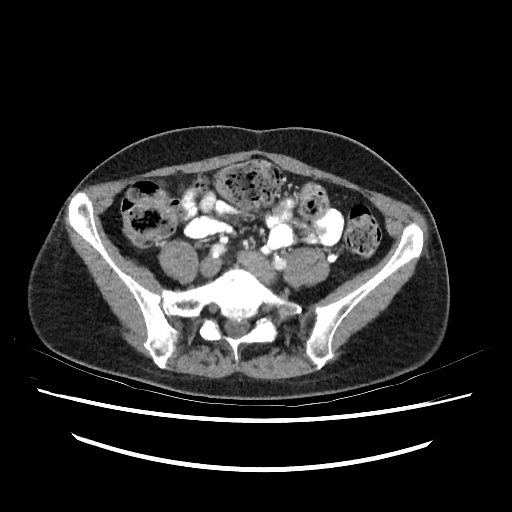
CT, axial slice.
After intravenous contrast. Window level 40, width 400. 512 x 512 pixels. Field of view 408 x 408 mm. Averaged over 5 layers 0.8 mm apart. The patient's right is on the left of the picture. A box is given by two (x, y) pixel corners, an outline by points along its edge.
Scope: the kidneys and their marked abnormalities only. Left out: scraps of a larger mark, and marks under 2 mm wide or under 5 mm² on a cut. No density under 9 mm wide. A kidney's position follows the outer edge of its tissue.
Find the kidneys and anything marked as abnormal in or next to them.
The slice lies below the level of the kidneys, by about 6 cm; no kidney tissue is cut.